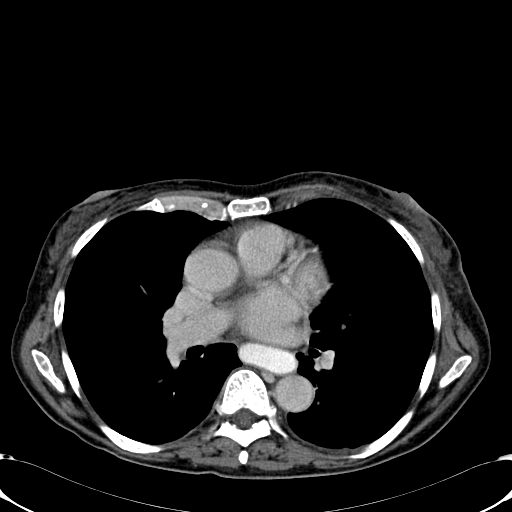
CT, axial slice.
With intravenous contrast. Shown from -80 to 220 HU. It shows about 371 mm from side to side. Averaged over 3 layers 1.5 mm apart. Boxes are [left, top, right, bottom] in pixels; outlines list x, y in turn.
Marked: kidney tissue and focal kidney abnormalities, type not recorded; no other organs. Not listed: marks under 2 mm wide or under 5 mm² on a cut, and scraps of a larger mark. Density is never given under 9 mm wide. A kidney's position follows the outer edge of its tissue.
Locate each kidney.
The slice lies above the level of the kidneys, by about 17 cm; no kidney tissue is cut.
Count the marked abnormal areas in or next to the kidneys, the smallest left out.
None.